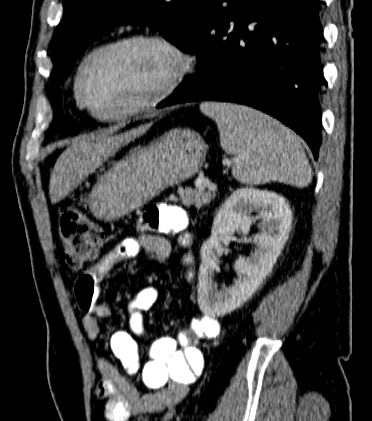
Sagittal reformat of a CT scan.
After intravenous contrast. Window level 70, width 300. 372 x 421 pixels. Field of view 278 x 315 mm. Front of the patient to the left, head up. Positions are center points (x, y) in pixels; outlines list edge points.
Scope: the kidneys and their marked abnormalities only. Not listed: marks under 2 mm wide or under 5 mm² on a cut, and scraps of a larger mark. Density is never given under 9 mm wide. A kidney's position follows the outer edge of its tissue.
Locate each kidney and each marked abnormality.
Left kidney tissue: outline (238, 188) (263, 188) (284, 197) (289, 203) (289, 207) (291, 209) (291, 227) (288, 237) (271, 272) (245, 303) (232, 313) (228, 313) (221, 317) (215, 317) (211, 319) (201, 311) (198, 305) (198, 275) (201, 264) (201, 249) (206, 239) (211, 233) (212, 227) (215, 223) (215, 217) (222, 205) (226, 202) (228, 197).
The left kidney shows no marked lesion here.